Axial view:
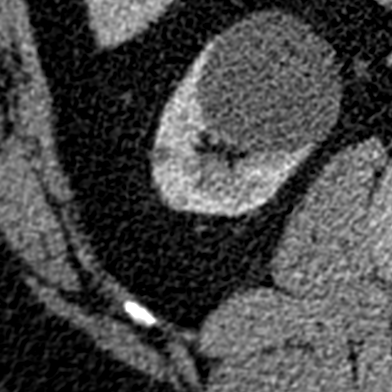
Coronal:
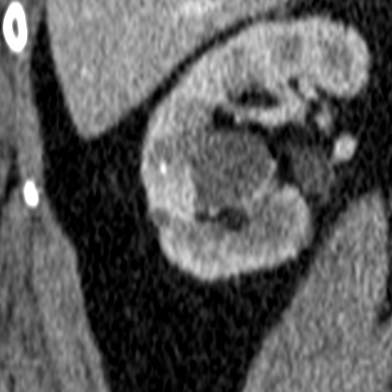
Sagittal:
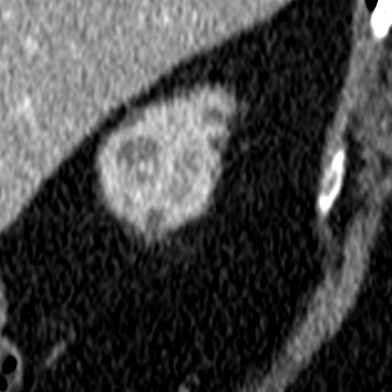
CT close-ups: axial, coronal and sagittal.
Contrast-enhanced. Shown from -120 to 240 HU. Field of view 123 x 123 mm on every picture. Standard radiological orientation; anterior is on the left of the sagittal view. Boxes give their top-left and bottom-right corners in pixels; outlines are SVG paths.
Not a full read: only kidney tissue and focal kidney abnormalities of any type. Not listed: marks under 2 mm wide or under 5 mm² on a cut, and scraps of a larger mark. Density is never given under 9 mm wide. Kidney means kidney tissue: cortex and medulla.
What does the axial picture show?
Right kidney tissue: outline M206 47L211 50L198 81V110L203 115L210 132L209 136H203L198 140V157L204 163L210 166H236L240 162L239 150L241 148L249 151H276L278 149H297L308 145L310 147L290 168L280 180V185L256 211L246 216H241L240 218H232L228 221L202 216L176 203H171L158 190L156 183L155 165L167 163L172 151L168 146L154 144L158 127L161 123L163 110L173 95V92L183 80L188 67Z, at the level of its lower third.
7 by 7 mm lesion of the right kidney, lateral part, at x1=149 y1=142 x2=174 y2=166.
46 by 45 mm lesion of the right kidney, anteromedial part, outline M260 10H284L312 27L327 43L342 80V105L334 126L321 139L298 149L248 151L241 146L213 136L208 131V126L198 111V80L213 45L218 40V37L238 20Z; mean about 10 HU, close to water in density, hypodense to the adjacent parenchyma (105 HU).
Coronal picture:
Right kidney tissue: outline M303 15L324 17L332 22L349 26L356 31L366 50L369 77L358 91L351 94L329 92L317 84L312 83L305 74H298L291 80L275 87L251 89L241 93L210 120V144L192 162L193 168L190 172L189 180L209 194L206 200L211 205V210L208 212H200L196 215L202 222L214 226H236L239 223L236 216V204L242 203L247 205L249 200L265 187L288 193L305 204L309 235L297 249L269 265L224 278H209L196 274L181 267L165 248L159 235V228L168 226L171 223V217L160 208L151 209L149 207L145 186L141 182V161L148 132L153 124L157 109L174 90L183 76L198 61L243 28L255 22L271 18H296Z.
- Lesion of the right kidney, lateral lower third, 7 by 6 mm, at x1=149 y1=206 x2=173 y2=230.
- Lesion of the right kidney, 28 by 24 mm, at x1=187 y1=134 x2=277 y2=208.
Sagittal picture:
Right kidney tissue: outline M202 89L216 90L221 99L231 105L228 116H223L221 110L216 107L206 110V118L209 121L216 123L223 121L225 123L220 134L210 136L207 139L209 149L216 158V165L213 186L206 205L192 219L179 226L167 229L160 236L151 235V228L163 219V215L153 208H150L145 215L146 232L140 234L111 206L102 192L99 186V151L107 139L118 130L123 127L133 126L141 121L153 104L167 99L190 97Z.
- Right renal lesion, at x1=118 y1=190 x2=135 y2=209; under 5 mm on this cut.
- 8 by 6 mm lesion of the right kidney, anterior part, at x1=121 y1=105 x2=147 y2=129.
- Lesion of the right kidney, lower third, 9 by 6 mm, at x1=142 y1=205 x2=166 y2=236.
- Lesion of the right kidney, posterior part, 6 by 5 mm, at x1=203 y1=105 x2=222 y2=124.
- 6 by 6 mm lesion of the right kidney, posterior part, at x1=205 y1=134 x2=226 y2=157.
Axial x1=149 y1=142 x2=174 y2=166, coronal x1=149 y1=206 x2=173 y2=230 and sagittal x1=142 y1=205 x2=166 y2=236 show the same lesion: right kidney, lateral lower third, 7 x 6 x 8 mm (transverse x AP x craniocaudal).